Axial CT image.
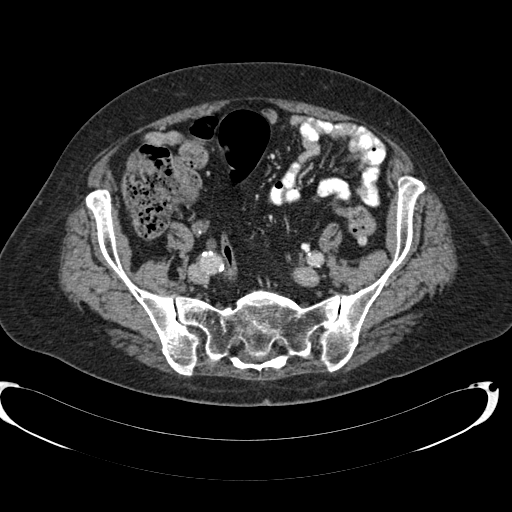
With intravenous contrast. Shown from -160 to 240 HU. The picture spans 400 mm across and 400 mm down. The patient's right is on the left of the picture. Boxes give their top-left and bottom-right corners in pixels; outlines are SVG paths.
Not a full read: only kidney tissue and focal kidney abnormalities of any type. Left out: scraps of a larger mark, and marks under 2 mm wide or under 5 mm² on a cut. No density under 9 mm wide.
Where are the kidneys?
This slice is roughly 5 cm below the level of the kidneys and shows no kidney.
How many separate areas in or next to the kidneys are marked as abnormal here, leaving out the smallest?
None.